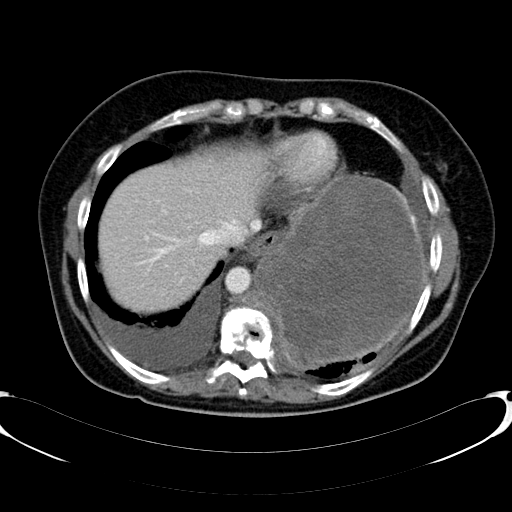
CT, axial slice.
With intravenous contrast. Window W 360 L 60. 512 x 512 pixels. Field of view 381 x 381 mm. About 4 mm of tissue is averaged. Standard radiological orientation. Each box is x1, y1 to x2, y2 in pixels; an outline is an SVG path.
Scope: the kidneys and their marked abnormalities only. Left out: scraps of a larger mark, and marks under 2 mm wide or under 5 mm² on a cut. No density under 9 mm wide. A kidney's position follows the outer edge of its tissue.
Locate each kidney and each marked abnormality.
The slice lies above the level of the kidneys, by about 3 cm; no kidney tissue is cut.